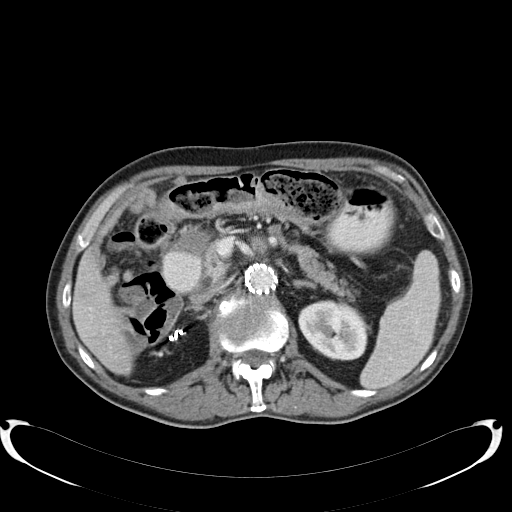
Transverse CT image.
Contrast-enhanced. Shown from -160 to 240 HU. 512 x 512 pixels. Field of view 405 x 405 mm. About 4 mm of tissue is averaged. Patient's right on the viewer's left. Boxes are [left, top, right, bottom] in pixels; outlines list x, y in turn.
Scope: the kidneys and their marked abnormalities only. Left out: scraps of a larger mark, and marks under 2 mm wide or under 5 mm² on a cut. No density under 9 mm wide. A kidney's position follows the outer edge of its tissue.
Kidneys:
No right kidney on this image. The left renal parenchyma is at [297, 300, 369, 362]; the slice crosses its upper pole.
No focal lesion is recorded in the left kidney on this cut.